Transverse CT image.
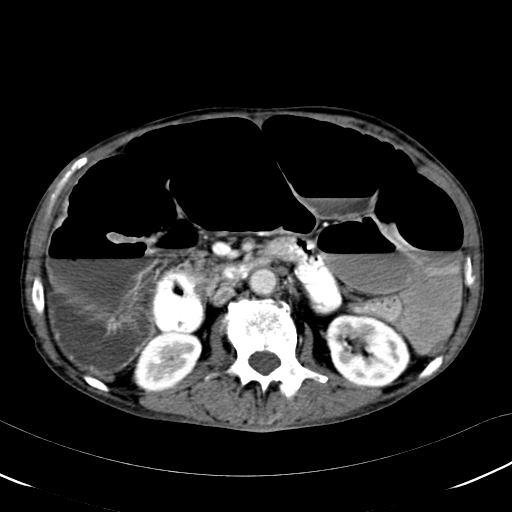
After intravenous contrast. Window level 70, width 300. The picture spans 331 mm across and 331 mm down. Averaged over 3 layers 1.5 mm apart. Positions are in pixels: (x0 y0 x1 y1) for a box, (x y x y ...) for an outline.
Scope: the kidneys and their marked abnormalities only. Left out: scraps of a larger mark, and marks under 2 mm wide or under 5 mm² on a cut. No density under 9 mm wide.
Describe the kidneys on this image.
Right kidney (135 332 203 392), cut through its lower pole. Left kidney tissue: (327 314 411 388).
No abnormality is recorded in either kidney on this cut.